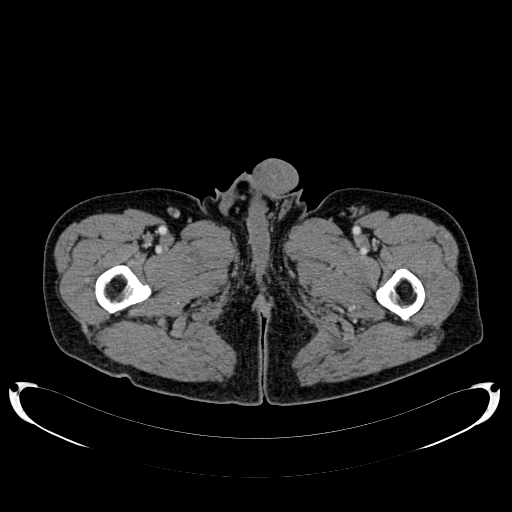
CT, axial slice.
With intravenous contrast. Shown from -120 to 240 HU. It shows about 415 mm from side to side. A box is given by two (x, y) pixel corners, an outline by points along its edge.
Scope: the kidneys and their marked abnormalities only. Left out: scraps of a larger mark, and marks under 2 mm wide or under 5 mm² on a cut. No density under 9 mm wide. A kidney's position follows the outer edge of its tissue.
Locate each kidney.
No kidney is on this slice, which lies about 26 cm below the level of the kidneys.
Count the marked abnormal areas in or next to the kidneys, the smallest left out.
None.